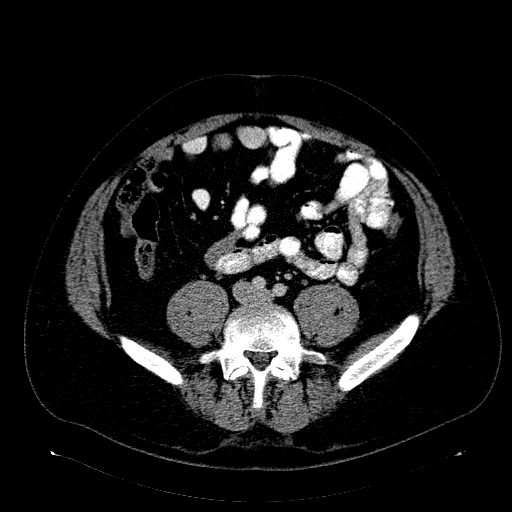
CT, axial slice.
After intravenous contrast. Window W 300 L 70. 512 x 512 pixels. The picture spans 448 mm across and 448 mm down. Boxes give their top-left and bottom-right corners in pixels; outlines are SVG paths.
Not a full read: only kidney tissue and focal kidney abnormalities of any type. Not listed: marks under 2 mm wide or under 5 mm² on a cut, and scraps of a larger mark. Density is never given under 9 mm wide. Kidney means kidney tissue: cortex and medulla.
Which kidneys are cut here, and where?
The slice lies below the level of the kidneys, by roughly 6 cm; no kidney tissue is cut.
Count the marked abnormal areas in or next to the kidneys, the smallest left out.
None.